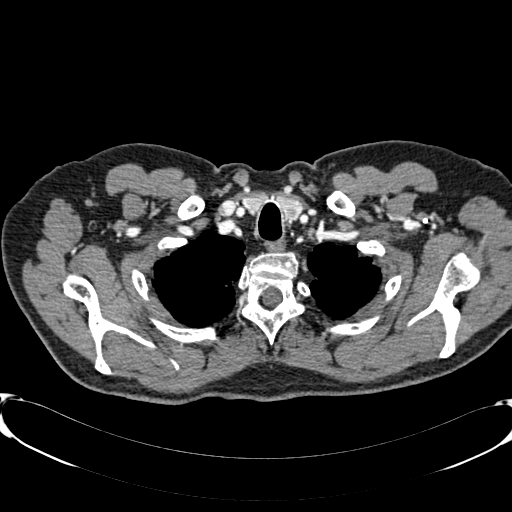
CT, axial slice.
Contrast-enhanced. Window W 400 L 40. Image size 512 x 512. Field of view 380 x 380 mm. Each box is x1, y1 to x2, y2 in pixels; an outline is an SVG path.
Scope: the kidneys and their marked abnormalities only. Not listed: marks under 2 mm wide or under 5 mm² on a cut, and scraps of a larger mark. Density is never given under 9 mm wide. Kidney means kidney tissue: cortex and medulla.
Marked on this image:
The slice lies above the level of the kidneys, by about 29 cm; no kidney tissue is cut.